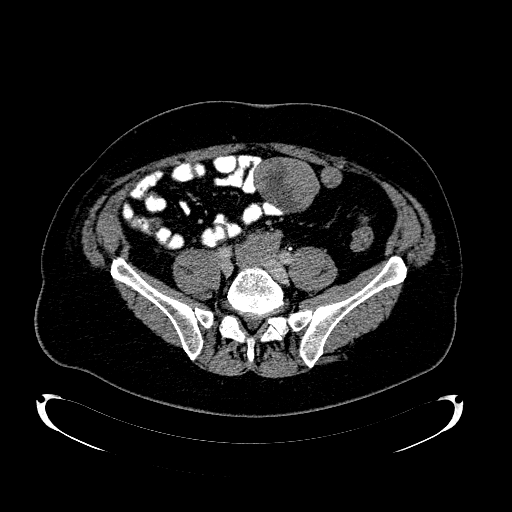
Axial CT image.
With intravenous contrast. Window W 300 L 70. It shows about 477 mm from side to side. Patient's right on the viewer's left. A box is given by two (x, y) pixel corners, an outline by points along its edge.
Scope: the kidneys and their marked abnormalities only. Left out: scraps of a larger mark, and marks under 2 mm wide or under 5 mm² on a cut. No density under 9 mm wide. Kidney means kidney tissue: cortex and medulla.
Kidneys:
This slice is about 8 cm below the level of the kidneys and shows no kidney.